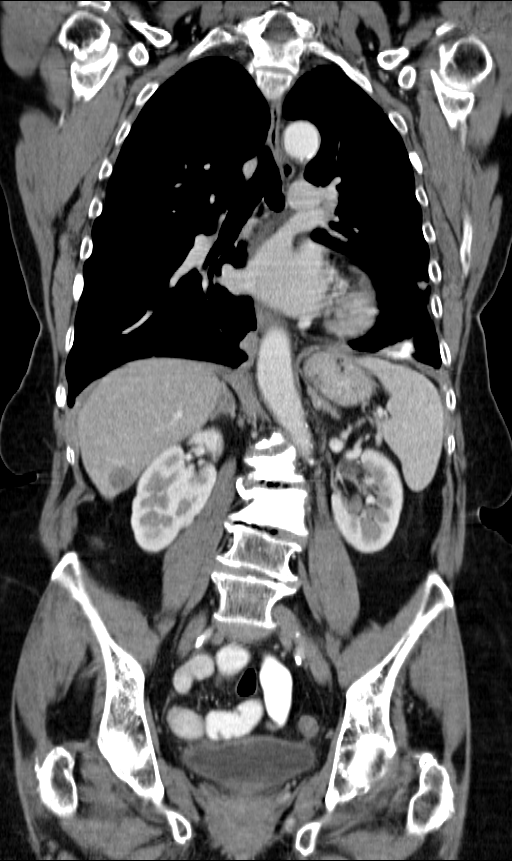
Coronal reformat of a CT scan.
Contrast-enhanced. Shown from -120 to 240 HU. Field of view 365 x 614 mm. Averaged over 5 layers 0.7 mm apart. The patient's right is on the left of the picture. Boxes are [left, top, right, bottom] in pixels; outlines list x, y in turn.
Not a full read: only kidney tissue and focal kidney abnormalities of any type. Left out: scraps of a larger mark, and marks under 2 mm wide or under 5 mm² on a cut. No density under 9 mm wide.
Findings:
Right kidney tissue: in two parts, outline [176, 445, 180, 445, 184, 451, 186, 456, 184, 465, 186, 467, 196, 468, 198, 465, 202, 463, 211, 463, 216, 468, 217, 472, 215, 484, 201, 513, 190, 526, 184, 528, 176, 536, 173, 542, 162, 551, 145, 551, 137, 542, 131, 524, 133, 512, 133, 500, 137, 493, 138, 482, 143, 472, 154, 458, 167, 448] and outline [209, 429, 216, 430, 221, 436, 222, 439, 221, 450, 219, 454, 216, 456, 210, 455, 198, 446, 192, 446, 191, 445, 191, 438, 195, 433, 199, 431]. Left kidney [330, 448, 405, 555].
The left kidney shows no marked abnormality here.